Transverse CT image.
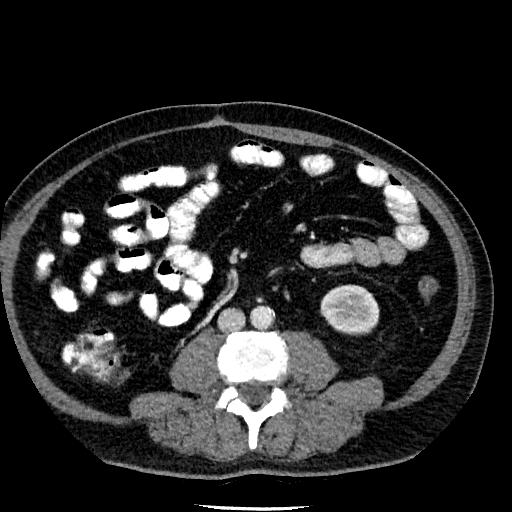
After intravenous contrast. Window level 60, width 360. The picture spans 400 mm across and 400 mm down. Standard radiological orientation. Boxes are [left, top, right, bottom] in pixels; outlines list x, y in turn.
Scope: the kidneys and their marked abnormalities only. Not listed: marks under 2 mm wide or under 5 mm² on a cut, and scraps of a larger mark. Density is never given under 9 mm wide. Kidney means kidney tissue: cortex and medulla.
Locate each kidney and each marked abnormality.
The right kidney is not seen on this cut. Left kidney tissue: outline [348, 285, 359, 286, 369, 292, 379, 309, 379, 320, 375, 326, 367, 332, 341, 331, 337, 329, 325, 316, 323, 308, 321, 313, 321, 304, 325, 297, 335, 288], at the level of its lower pole.
No focal abnormality is marked in the left kidney on this image.